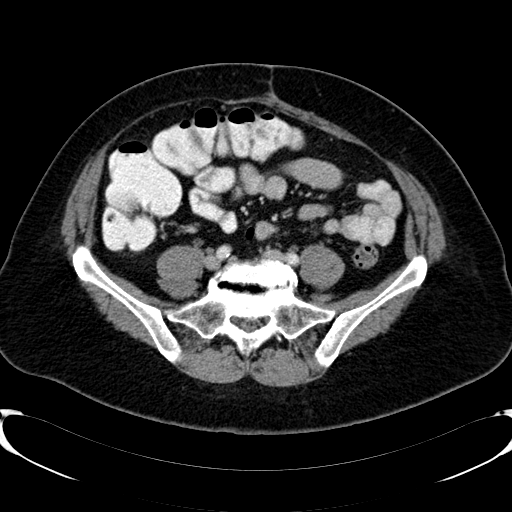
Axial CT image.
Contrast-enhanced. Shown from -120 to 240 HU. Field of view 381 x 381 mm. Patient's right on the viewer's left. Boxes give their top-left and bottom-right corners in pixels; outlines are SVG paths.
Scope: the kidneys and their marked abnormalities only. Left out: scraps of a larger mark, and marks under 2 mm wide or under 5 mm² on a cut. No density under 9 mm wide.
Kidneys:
This slice is about 5 cm below the level of the kidneys and shows no kidney.